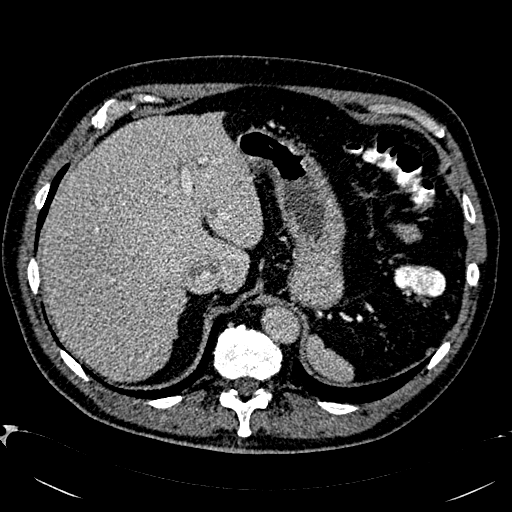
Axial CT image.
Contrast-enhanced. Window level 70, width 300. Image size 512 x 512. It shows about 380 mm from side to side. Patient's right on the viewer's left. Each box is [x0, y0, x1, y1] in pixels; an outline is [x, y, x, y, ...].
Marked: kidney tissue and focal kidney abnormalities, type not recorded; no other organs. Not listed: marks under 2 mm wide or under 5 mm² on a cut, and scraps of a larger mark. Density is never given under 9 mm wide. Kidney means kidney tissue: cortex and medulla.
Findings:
No kidney is on this slice, which lies about 3 cm above the level of the kidney.